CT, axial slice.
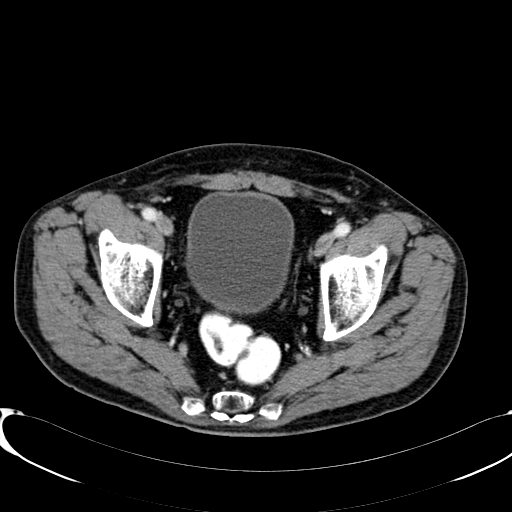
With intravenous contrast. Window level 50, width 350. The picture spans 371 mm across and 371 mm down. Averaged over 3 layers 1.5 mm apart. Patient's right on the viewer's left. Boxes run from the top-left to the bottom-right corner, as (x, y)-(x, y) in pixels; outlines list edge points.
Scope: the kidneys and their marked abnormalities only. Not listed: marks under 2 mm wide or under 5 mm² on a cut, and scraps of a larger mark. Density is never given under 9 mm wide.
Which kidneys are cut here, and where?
No kidney is on this slice, which lies roughly 15 cm below the level of the kidneys.
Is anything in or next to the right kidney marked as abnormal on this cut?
No.
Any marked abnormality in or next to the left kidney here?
No.